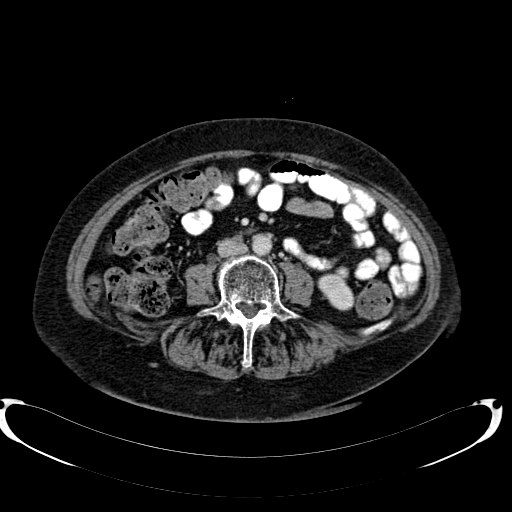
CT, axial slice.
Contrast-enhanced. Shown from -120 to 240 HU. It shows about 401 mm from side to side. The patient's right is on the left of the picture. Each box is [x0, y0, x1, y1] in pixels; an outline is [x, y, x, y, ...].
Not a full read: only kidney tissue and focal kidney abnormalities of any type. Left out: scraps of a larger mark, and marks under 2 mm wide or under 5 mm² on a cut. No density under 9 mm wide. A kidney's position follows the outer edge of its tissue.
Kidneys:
No right kidney on this image. Left kidney [316, 273, 356, 312]; the slice crosses its lower pole.
No focal abnormality is marked in the left kidney on this image.